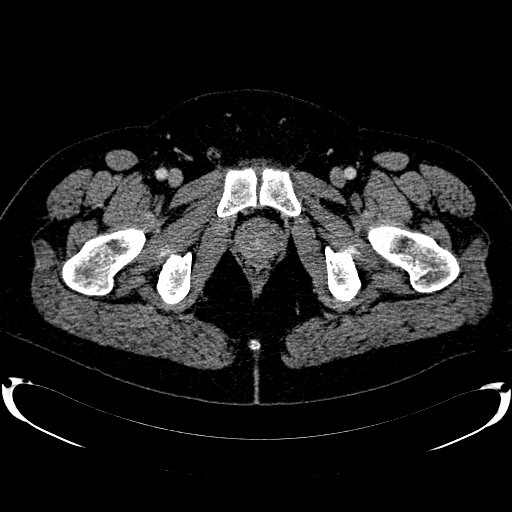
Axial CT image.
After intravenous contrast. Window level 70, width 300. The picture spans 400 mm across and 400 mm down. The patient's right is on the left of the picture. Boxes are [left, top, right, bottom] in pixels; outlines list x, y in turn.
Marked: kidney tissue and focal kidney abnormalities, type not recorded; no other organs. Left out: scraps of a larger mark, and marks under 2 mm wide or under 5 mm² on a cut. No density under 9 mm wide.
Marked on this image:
The slice lies below the level of the kidneys, by about 21 cm; no kidney tissue is cut.